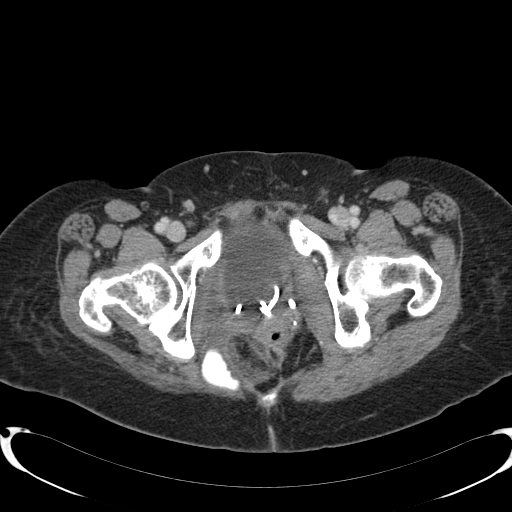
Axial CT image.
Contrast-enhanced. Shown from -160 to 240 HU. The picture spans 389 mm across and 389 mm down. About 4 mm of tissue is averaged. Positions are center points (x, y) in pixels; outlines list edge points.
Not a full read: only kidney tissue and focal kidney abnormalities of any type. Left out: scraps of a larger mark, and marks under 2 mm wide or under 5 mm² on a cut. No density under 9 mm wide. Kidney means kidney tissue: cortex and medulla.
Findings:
This slice is roughly 19 cm below the level of the kidneys and shows no kidney.